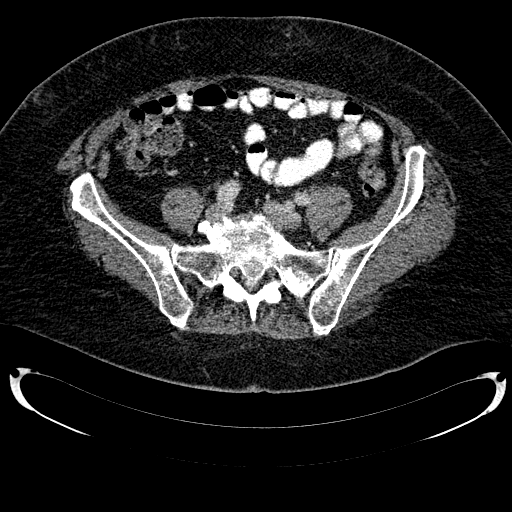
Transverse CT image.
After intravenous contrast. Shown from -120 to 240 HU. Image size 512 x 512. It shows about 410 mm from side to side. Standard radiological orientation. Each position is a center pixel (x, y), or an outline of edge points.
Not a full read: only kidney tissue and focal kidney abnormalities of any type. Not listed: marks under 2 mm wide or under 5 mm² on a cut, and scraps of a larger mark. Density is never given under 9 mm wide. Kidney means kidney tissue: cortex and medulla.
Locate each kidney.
No kidney is on this slice, which lies roughly 4 cm below the level of the kidney.
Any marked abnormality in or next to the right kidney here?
No.
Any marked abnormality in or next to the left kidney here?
No.